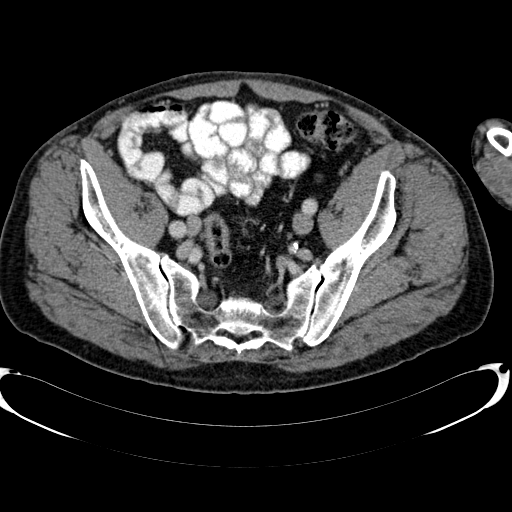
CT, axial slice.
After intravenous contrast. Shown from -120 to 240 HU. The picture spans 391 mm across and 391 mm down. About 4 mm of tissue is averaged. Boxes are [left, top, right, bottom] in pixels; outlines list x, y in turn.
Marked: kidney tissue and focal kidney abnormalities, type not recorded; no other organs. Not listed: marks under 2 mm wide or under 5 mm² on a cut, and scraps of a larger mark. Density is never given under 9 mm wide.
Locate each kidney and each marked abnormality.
No kidney is on this slice, which lies roughly 10 cm below the level of the kidneys.